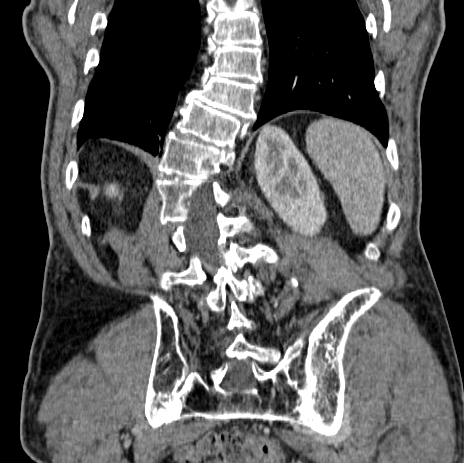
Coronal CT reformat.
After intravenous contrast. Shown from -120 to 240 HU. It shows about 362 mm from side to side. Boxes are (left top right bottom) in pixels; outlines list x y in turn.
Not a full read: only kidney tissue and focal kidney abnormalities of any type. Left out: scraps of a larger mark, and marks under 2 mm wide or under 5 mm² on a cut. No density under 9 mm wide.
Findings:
Right kidney tissue: (105 182 118 198). Left kidney tissue: outline (266 127 280 127 289 136 298 151 305 158 317 182 322 198 324 200 326 209 326 221 325 224 322 226 320 232 316 236 303 236 297 232 294 232 273 209 273 207 270 205 269 201 258 184 255 169 256 146 258 137).
No abnormality is recorded in either kidney on this cut.